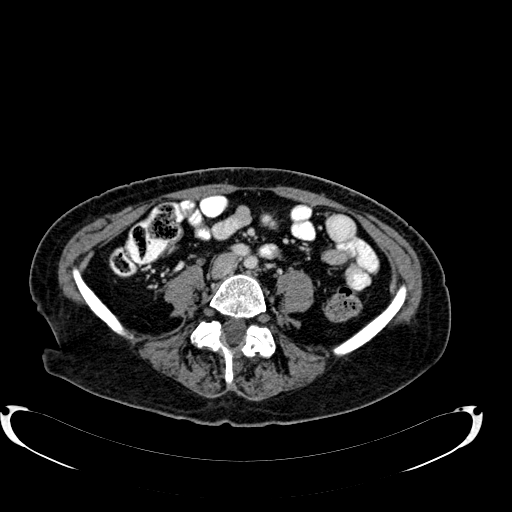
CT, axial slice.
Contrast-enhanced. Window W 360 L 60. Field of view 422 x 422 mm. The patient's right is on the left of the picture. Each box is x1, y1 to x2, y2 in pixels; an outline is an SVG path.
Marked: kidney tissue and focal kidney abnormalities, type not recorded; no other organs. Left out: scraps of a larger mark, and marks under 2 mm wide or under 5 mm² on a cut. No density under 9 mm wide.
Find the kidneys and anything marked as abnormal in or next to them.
No kidney is on this slice, which lies roughly 4 cm below the level of the kidneys.